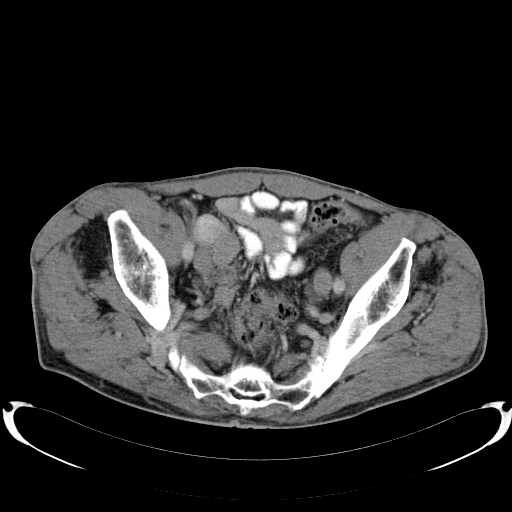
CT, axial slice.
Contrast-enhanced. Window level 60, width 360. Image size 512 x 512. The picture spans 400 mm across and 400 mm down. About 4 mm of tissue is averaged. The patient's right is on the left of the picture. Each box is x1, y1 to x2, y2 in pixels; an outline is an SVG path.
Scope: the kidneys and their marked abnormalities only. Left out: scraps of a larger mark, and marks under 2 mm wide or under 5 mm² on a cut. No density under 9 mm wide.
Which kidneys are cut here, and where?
This slice is roughly 10 cm below the level of the kidneys and shows no kidney.
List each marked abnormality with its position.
None.